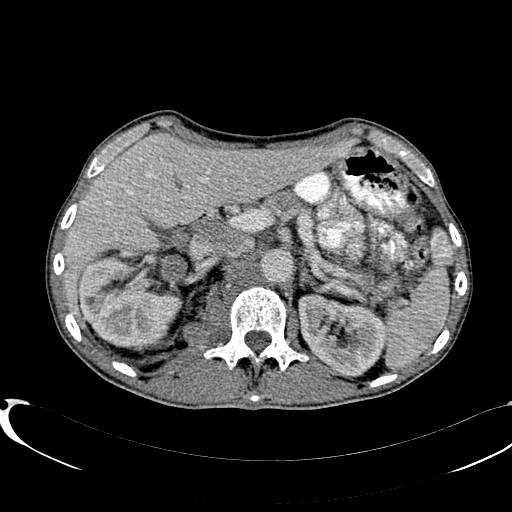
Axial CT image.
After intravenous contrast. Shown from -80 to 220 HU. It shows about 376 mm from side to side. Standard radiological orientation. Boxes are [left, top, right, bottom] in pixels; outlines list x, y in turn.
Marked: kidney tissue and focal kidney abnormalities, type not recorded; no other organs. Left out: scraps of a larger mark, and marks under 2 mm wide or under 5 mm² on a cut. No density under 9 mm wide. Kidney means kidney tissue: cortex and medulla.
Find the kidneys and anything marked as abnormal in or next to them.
Right kidney [77, 255, 186, 351]. Left kidney tissue: [297, 293, 386, 378].
0.8 x 0.6 cm lesion of the right kidney, lateral part, at [85, 296, 96, 306].
No focal abnormality is marked in the left kidney on this image.